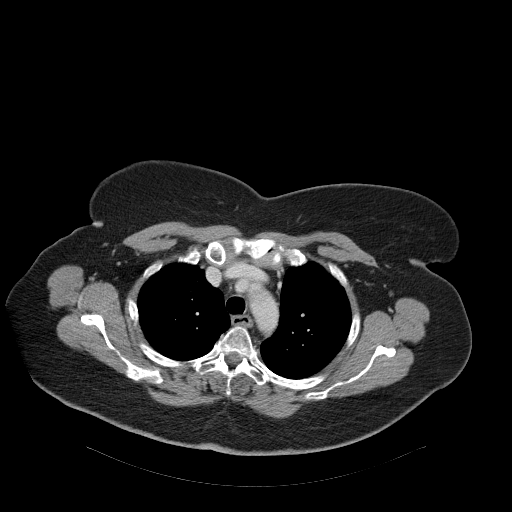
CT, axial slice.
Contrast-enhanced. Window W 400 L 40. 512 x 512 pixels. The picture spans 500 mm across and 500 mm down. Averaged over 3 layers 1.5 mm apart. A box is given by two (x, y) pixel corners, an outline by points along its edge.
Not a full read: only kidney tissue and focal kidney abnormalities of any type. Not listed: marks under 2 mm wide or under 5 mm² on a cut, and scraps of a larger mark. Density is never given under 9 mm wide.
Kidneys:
This slice is about 20 cm above the level of the kidneys and shows no kidney.